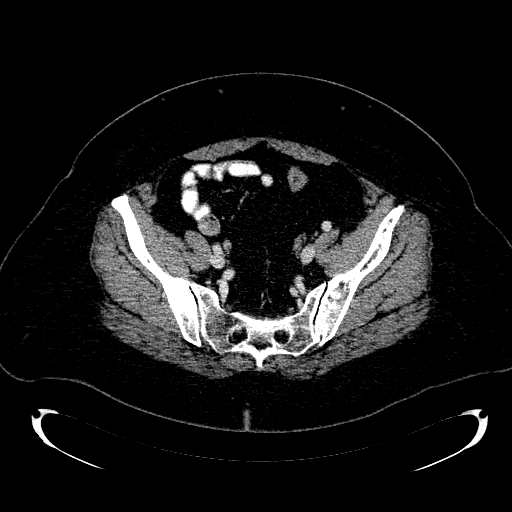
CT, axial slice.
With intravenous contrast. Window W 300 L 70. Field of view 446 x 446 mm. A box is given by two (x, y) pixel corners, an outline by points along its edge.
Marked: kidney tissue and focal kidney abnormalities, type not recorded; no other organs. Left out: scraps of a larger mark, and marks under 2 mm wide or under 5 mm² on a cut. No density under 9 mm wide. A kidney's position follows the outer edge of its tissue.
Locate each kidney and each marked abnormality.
This slice is roughly 9 cm below the level of the kidneys and shows no kidney.